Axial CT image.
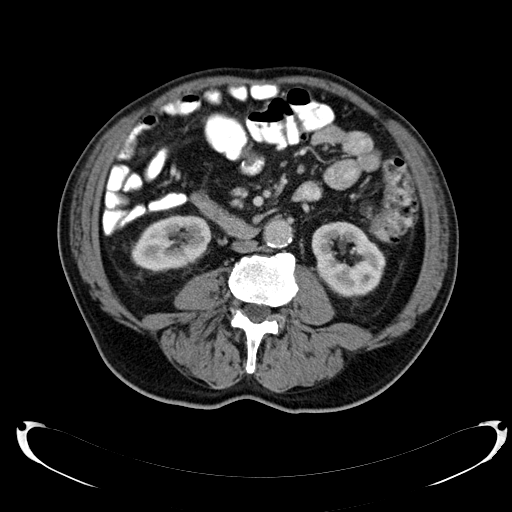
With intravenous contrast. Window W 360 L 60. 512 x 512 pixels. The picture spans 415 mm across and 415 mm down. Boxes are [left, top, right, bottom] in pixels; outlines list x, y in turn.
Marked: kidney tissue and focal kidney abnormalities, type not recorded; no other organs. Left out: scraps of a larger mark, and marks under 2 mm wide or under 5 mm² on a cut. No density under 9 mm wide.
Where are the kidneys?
Right kidney tissue: outline [173, 216, 186, 216, 188, 218, 196, 217, 201, 219, 204, 223, 205, 221, 207, 222, 210, 228, 211, 238, 205, 251, 196, 260, 177, 268, 154, 270, 138, 265, 133, 257, 133, 250, 135, 244, 142, 234, 153, 224], at the level of its lower pole. Left kidney tissue: outline [334, 222, 347, 222, 361, 229, 369, 238, 369, 240, 378, 246, 382, 254, 384, 255, 384, 274, 381, 277, 379, 285, 369, 294, 363, 296, 339, 295, 337, 292, 333, 291, 324, 283, 320, 275, 318, 274, 317, 259, 312, 249, 313, 233, 318, 228, 327, 225, 328, 223].
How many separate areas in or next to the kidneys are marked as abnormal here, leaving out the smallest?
One.
- Left renal abnormality, at [363, 274, 370, 281]; under 5 mm on this cut.
No abnormality is recorded in the right kidney on this cut.